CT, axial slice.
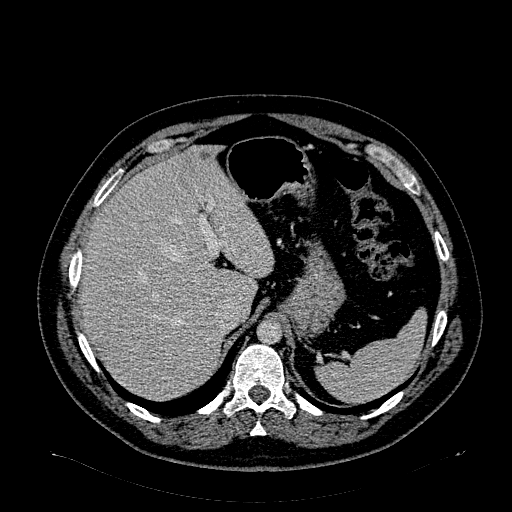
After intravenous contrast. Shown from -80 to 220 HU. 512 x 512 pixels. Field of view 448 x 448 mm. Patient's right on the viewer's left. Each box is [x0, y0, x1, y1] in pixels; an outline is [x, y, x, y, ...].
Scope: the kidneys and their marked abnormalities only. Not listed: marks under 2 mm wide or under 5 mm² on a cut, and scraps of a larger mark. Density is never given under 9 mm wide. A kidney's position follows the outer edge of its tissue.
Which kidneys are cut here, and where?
No kidney is on this slice, which lies about 3 cm above the level of the kidneys.
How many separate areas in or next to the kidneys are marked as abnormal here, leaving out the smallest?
None.